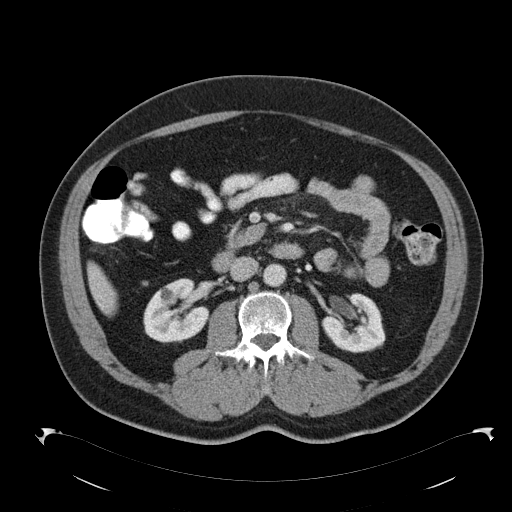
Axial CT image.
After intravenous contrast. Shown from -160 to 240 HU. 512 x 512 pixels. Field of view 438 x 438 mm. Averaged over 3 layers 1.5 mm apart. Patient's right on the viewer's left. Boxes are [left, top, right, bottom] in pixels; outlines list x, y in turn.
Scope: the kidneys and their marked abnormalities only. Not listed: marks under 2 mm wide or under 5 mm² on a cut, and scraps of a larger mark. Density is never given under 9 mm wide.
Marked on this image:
Right kidney tissue: outline [180, 279, 190, 280, 192, 282, 192, 290, 185, 298, 176, 299, 169, 308, 169, 311, 173, 312, 176, 315, 176, 319, 183, 319, 193, 309, 206, 307, 208, 309, 206, 322, 202, 330, 193, 337, 183, 340, 160, 342, 147, 335, 145, 332, 144, 314, 146, 306, 153, 296, 157, 293, 160, 293, 161, 299, 165, 302, 171, 299, 175, 295, 175, 294, 166, 286]; the slice crosses its mid portion. The left renal parenchyma is at [320, 292, 387, 354]; the slice crosses its mid portion.
14 by 12 mm lesion of the right kidney, anterior part, at [159, 286, 176, 303]; attenuation near 15 HU, lower than the kidney tissue beside it (about 130 HU).
The left kidney shows no marked lesion here.